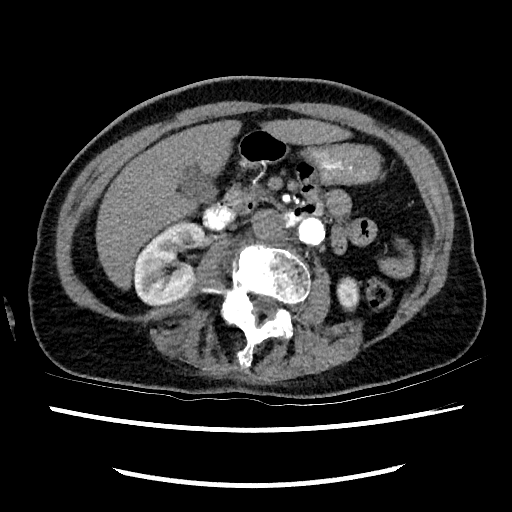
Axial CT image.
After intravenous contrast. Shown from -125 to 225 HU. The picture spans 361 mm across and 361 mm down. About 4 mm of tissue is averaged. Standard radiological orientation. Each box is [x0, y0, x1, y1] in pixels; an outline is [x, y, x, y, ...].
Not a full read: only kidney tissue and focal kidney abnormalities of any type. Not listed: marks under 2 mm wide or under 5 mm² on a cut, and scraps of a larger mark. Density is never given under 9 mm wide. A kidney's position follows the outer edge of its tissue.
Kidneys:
Right kidney tissue: [133, 221, 208, 307], cut through its middle third. Left kidney tissue: [335, 276, 361, 309]; the slice crosses its lower third.
No focal abnormality is marked in either kidney on this image.